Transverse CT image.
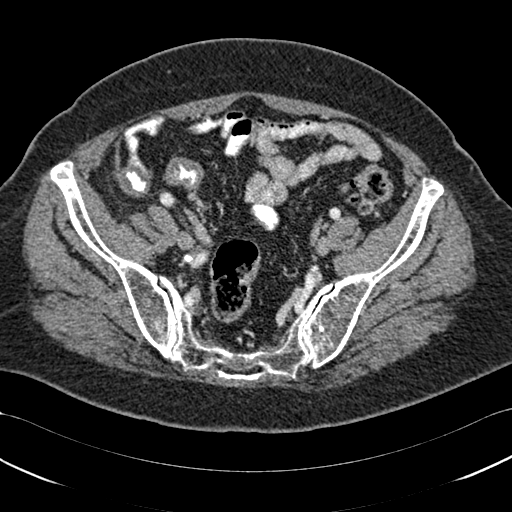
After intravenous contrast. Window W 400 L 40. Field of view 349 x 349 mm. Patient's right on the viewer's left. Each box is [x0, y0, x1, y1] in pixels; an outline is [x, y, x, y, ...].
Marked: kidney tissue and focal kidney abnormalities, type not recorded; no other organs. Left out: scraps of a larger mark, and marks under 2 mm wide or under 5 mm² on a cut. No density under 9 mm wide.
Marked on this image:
This slice is roughly 9 cm below the level of the kidneys and shows no kidney.